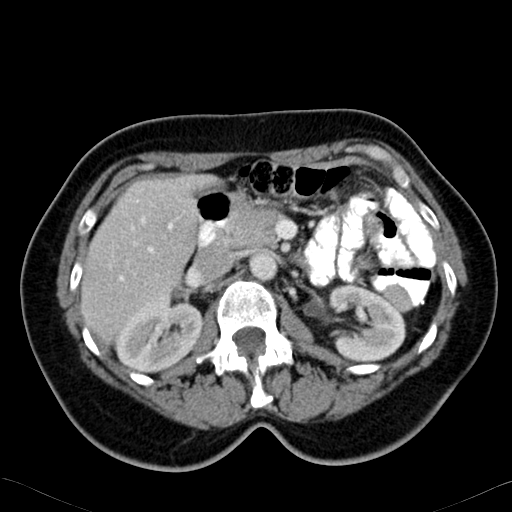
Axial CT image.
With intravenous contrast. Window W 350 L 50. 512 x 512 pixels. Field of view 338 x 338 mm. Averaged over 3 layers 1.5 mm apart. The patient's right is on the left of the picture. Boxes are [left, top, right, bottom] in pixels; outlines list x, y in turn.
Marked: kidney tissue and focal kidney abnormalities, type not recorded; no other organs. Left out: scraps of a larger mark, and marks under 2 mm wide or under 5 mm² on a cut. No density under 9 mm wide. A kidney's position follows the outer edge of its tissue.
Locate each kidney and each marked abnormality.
Right kidney [115, 295, 204, 374]; the slice crosses its upper pole. Left kidney tissue: [329, 284, 408, 364], cut through its mid portion.
No focal lesion is recorded in either kidney on this cut.